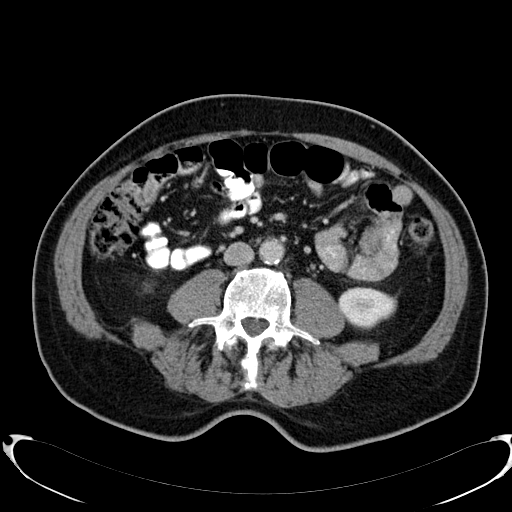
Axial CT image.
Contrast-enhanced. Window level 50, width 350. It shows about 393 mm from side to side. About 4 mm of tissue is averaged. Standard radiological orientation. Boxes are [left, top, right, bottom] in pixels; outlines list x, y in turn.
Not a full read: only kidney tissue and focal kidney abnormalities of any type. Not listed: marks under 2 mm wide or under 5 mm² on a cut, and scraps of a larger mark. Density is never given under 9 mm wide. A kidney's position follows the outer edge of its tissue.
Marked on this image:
This cut lies at the very end of the right kidney. The left renal parenchyma is at [338, 286, 398, 329], at the level of its lower third.
No abnormality is recorded in the left kidney on this cut.